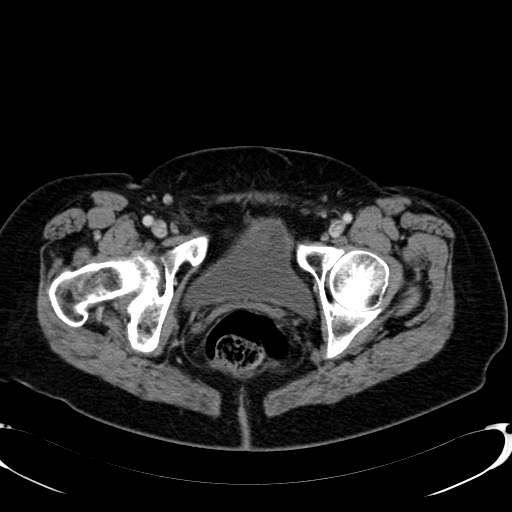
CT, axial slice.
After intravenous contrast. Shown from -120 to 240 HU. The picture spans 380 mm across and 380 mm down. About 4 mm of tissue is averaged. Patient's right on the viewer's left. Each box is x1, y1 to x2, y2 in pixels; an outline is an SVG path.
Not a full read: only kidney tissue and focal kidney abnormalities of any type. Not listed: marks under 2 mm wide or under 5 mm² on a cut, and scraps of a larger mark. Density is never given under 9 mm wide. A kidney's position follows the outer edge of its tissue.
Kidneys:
This slice is roughly 16 cm below the level of the kidneys and shows no kidney.